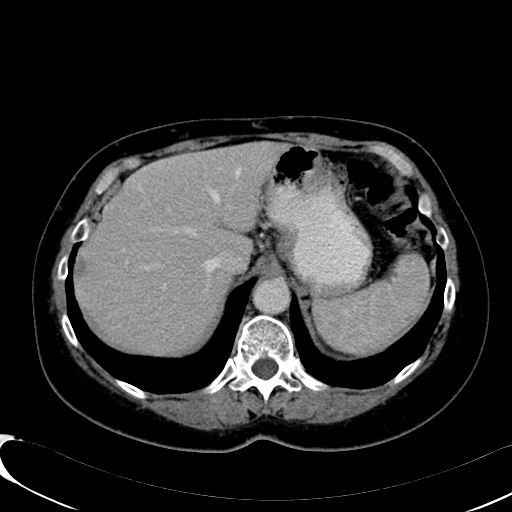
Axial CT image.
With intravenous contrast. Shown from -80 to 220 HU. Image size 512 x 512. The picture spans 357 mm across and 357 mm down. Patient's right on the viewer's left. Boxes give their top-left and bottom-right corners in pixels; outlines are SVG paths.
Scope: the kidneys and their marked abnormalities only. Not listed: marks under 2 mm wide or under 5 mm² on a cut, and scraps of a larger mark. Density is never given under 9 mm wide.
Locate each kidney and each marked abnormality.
No kidney is on this slice, which lies less than 3 cm above the level of the kidneys.